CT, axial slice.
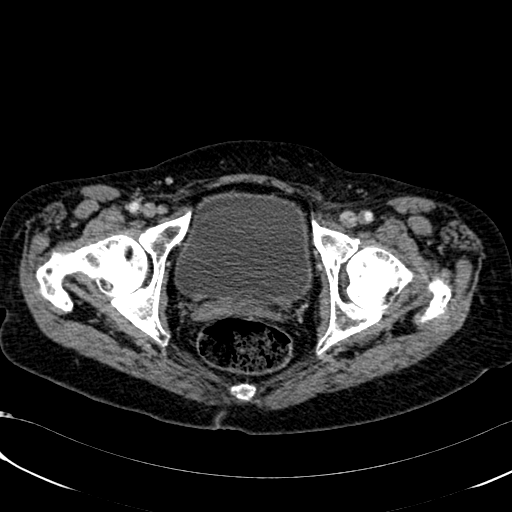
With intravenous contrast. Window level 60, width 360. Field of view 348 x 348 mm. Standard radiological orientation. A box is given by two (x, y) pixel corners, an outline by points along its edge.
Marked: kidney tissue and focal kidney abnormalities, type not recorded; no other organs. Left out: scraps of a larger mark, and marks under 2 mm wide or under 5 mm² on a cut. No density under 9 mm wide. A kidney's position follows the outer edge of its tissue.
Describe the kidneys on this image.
No kidney is on this slice, which lies about 16 cm below the level of the kidneys.